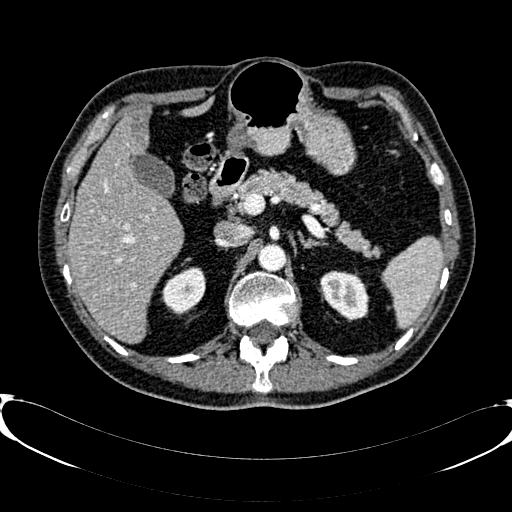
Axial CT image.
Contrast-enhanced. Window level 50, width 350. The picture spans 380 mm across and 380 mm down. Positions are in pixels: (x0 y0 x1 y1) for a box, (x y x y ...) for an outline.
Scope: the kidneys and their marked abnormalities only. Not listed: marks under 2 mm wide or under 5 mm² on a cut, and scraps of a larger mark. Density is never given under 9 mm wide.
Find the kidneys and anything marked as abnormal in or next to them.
The right renal parenchyma is at (161 266 207 315), cut through its upper pole. Left kidney tissue: (319 270 370 321), cut through its upper pole.
No focal lesion is recorded in either kidney on this cut.